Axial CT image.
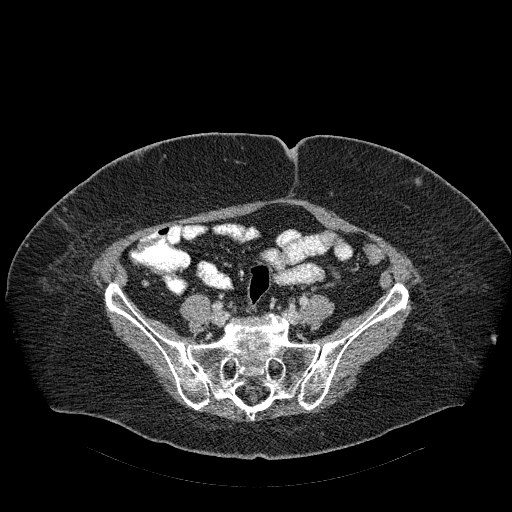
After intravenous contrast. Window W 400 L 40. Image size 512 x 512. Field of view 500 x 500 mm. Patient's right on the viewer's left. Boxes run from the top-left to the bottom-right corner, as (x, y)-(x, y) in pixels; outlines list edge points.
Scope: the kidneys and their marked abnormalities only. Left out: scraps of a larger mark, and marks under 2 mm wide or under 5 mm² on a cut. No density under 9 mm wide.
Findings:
This slice is roughly 9 cm below the level of the kidneys and shows no kidney.